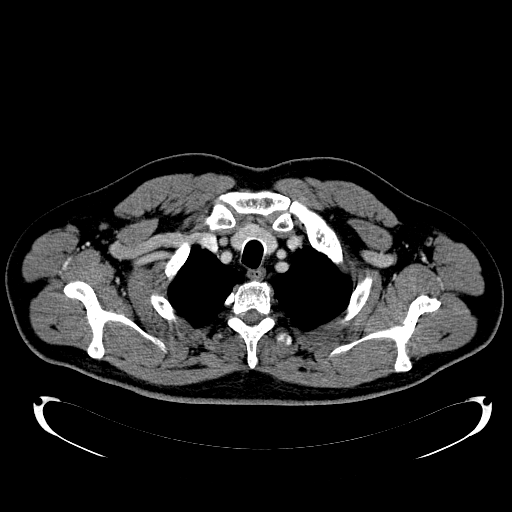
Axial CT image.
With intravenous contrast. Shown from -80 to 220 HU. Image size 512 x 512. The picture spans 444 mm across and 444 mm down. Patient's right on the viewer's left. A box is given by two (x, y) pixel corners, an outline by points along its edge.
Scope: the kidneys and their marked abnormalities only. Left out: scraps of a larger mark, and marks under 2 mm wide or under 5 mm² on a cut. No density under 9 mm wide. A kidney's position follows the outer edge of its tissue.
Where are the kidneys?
The slice lies above the level of the kidneys, by roughly 27 cm; no kidney tissue is cut.
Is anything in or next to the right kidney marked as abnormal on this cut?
No.
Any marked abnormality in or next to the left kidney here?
No.